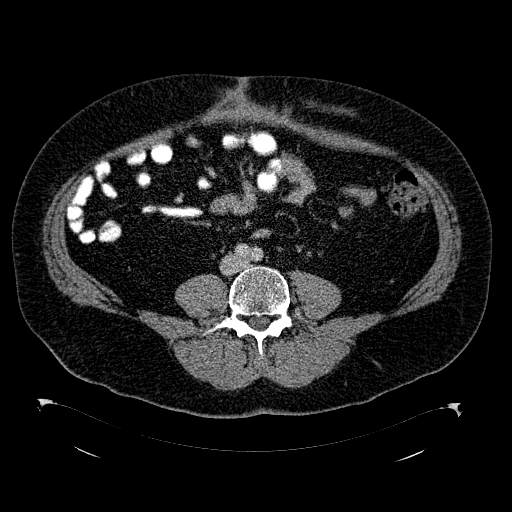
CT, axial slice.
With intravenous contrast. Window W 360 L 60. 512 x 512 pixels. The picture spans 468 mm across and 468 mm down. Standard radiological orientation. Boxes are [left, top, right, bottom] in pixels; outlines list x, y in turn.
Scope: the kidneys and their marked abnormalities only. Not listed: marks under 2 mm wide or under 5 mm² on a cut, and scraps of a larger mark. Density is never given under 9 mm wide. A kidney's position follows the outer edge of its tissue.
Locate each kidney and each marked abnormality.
This slice is roughly 3 cm below the level of the kidneys and shows no kidney.